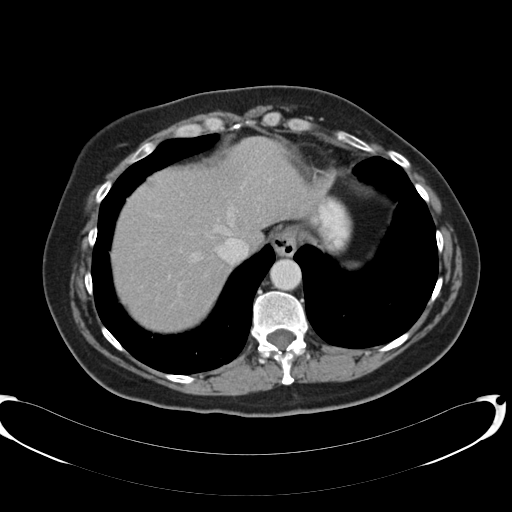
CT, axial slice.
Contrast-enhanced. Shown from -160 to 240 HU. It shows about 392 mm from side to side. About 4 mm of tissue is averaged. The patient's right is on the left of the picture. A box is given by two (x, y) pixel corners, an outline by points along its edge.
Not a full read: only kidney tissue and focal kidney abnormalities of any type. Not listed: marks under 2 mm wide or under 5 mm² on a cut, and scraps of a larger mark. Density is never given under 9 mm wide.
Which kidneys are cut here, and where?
This slice is about 3 cm above the level of the kidneys and shows no kidney.
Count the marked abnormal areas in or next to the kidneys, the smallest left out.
None.